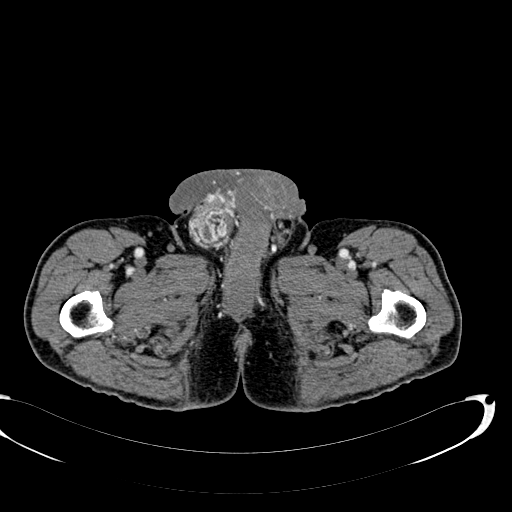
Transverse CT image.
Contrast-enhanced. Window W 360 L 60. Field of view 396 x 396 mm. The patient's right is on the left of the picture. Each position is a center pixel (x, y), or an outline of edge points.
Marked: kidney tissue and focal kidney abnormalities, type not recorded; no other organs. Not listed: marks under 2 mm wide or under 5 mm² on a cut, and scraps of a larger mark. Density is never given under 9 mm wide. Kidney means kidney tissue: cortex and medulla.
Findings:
The slice lies below the level of the kidney, by roughly 24 cm; no kidney tissue is cut.